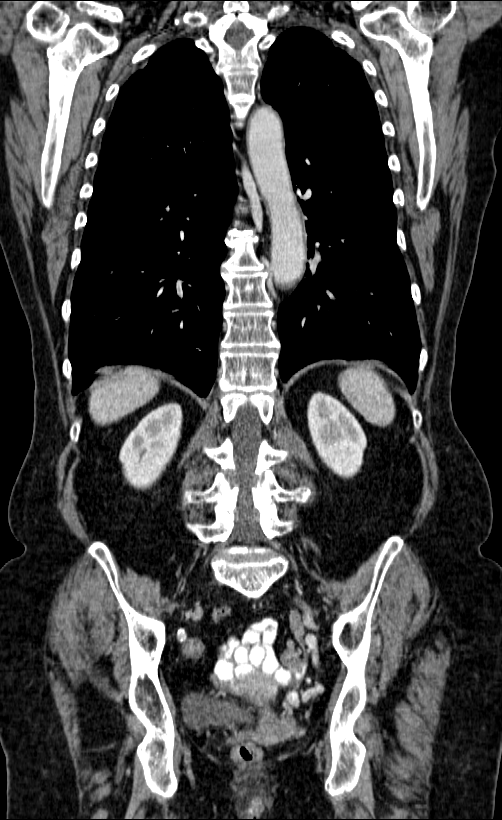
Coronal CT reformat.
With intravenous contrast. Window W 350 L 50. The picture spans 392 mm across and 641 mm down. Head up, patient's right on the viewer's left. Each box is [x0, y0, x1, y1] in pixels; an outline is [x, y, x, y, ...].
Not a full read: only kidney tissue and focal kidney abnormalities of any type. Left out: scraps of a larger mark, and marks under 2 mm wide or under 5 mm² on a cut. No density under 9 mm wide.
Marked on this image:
The right renal parenchyma is at [118, 401, 185, 490]. The left renal parenchyma is at [306, 390, 369, 478].
No focal abnormality is marked in either kidney on this image.